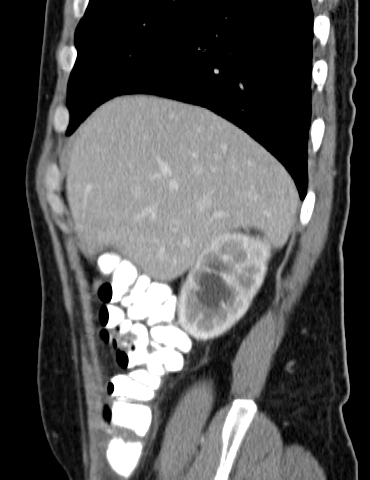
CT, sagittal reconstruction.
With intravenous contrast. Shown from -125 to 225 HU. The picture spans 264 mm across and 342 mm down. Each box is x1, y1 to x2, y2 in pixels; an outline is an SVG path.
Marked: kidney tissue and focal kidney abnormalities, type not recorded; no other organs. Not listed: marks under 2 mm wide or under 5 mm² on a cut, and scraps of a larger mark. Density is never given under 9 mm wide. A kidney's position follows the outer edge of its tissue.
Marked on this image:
Right kidney tissue: x1=177 y1=231 x2=271 y2=345.
The right kidney shows no marked lesion here.